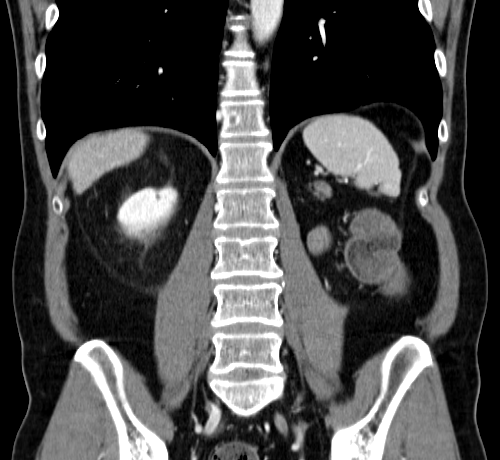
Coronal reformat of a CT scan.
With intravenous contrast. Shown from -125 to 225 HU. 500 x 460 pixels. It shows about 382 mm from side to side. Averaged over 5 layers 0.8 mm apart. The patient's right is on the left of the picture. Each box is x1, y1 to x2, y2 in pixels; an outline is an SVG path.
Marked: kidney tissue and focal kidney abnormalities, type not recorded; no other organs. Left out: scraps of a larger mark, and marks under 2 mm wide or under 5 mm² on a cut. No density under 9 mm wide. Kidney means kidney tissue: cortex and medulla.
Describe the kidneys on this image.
Right kidney x1=116 y1=186 x2=177 y2=238. No left kidney on this image.
Right renal focal abnormality, at x1=155 y1=194 x2=161 y2=201; smaller than 5 mm in this plane.